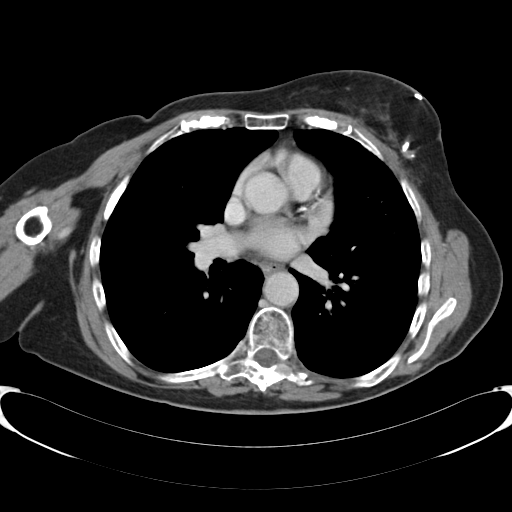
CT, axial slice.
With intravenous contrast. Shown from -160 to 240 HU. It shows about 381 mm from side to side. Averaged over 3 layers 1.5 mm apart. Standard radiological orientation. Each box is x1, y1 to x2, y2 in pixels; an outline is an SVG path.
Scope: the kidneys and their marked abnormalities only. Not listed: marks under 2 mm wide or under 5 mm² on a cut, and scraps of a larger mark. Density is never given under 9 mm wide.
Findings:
This slice is about 9 cm above the level of the kidneys and shows no kidney.